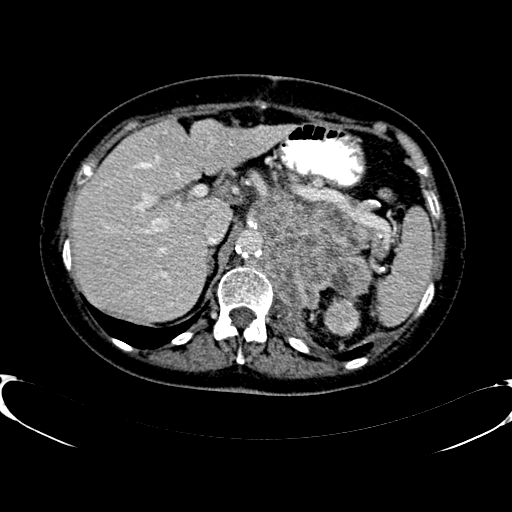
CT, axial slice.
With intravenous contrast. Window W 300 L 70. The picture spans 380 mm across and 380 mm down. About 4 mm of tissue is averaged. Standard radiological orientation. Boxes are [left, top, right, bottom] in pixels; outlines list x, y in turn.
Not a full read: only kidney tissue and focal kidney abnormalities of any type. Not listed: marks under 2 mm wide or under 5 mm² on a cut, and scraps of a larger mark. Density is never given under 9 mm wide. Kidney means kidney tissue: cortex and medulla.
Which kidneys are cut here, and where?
The slice lies above the level of the kidney, by about 3 cm; no kidney tissue is cut.
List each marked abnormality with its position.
None.